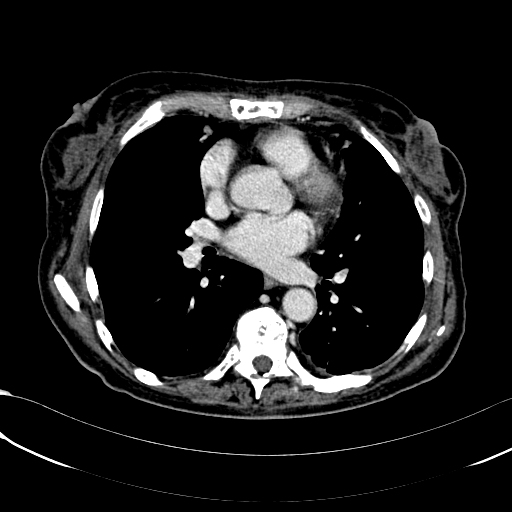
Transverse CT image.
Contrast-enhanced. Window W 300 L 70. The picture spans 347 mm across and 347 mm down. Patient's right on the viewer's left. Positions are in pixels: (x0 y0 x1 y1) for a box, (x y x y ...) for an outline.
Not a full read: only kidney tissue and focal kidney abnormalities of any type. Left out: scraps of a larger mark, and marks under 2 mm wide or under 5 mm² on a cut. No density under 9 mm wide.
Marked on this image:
The slice lies above the level of the kidneys, by about 9 cm; no kidney tissue is cut.